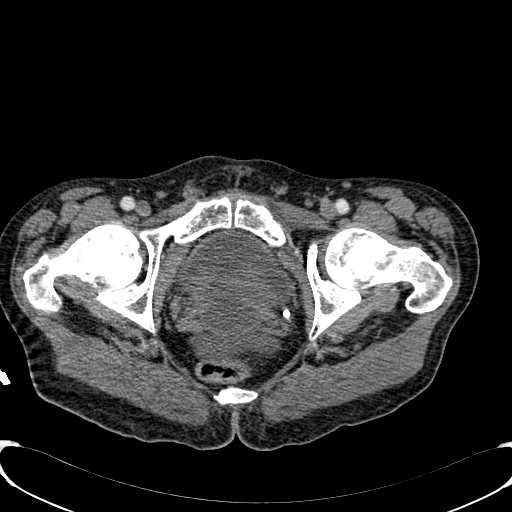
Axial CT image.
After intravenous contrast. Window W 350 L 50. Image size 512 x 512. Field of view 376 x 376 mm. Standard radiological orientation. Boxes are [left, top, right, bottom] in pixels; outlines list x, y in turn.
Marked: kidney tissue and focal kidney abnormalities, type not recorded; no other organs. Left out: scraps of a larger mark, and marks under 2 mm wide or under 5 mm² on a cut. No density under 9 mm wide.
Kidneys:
This slice is roughly 17 cm below the level of the kidneys and shows no kidney.